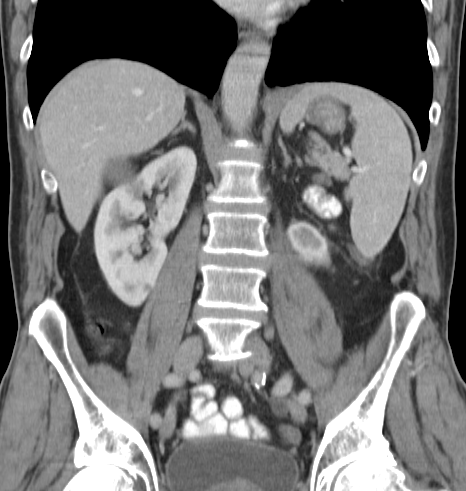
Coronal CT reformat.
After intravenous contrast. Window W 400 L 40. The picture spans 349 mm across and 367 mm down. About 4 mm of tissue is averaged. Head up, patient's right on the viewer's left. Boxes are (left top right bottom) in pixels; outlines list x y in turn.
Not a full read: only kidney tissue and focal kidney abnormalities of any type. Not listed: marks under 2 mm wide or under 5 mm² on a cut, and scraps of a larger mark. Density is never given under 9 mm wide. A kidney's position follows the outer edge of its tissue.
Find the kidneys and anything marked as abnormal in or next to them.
Right kidney tissue: outline (177 147 189 147 195 155 197 168 195 171 194 182 191 187 185 211 178 225 166 236 164 240 167 249 163 266 159 273 156 283 152 288 147 284 145 286 145 288 148 291 146 299 138 307 131 307 124 303 112 291 99 265 95 251 94 239 95 223 99 213 99 209 104 199 113 189 113 187 117 187 121 184 127 185 132 183 139 173 147 165 155 159). Left kidney (286 218 331 265).
- Abnormality of the right kidney, lateral upper third, 27 mm, at (100 154 138 187); average density 40 HU, lower than the kidney tissue beside it (about 115 HU).
- Abnormality of the right kidney, at (144 282 152 292); only its edge is cut here.
No abnormality is recorded in the left kidney on this cut.